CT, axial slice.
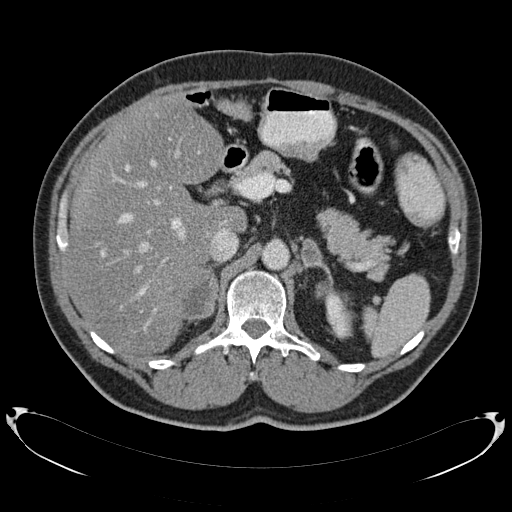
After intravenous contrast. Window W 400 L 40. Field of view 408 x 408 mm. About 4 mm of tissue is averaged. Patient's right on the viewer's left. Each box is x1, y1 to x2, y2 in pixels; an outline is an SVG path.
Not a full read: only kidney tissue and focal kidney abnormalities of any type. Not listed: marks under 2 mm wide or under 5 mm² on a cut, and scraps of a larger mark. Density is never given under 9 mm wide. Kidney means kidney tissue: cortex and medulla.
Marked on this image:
The right kidney is not seen on this cut. The left renal parenchyma is at x1=324 y1=291 x2=354 y2=339, at the level of its upper pole.
No focal abnormality is marked in the left kidney on this image.